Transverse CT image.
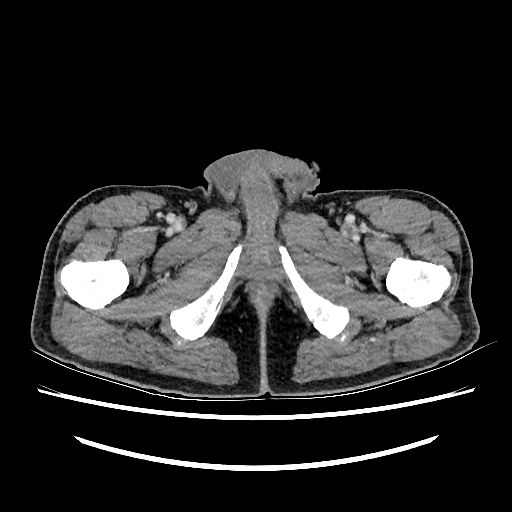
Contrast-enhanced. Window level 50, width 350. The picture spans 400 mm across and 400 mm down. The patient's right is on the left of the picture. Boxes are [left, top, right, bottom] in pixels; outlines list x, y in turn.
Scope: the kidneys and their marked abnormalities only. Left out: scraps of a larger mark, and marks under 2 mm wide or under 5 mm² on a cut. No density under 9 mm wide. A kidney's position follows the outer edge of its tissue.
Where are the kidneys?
This slice is about 22 cm below the level of the kidneys and shows no kidney.
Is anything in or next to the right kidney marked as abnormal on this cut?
No.
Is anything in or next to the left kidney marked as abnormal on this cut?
No.